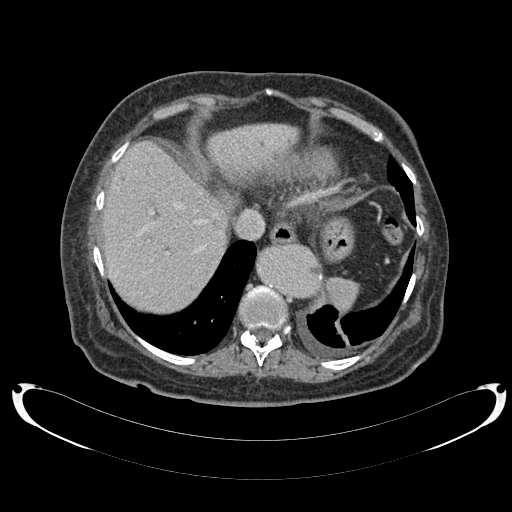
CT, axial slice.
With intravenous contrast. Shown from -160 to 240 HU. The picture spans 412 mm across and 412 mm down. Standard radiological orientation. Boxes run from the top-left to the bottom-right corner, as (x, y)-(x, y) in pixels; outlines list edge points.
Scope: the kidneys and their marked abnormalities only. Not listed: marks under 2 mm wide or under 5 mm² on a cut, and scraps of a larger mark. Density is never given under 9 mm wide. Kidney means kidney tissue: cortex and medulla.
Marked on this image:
No kidney is on this slice, which lies about 5 cm above the level of the kidneys.